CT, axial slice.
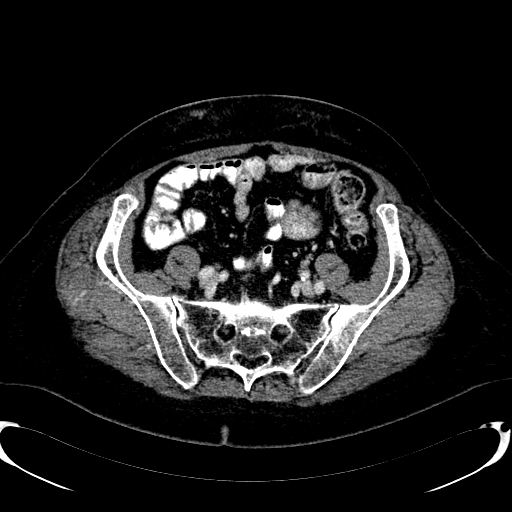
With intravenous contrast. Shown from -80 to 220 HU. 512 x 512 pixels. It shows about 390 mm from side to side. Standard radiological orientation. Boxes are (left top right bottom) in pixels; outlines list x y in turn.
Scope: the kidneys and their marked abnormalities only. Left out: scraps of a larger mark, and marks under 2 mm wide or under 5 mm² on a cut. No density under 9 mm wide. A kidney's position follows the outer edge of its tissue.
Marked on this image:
The slice lies below the level of the kidney, by about 8 cm; no kidney tissue is cut.